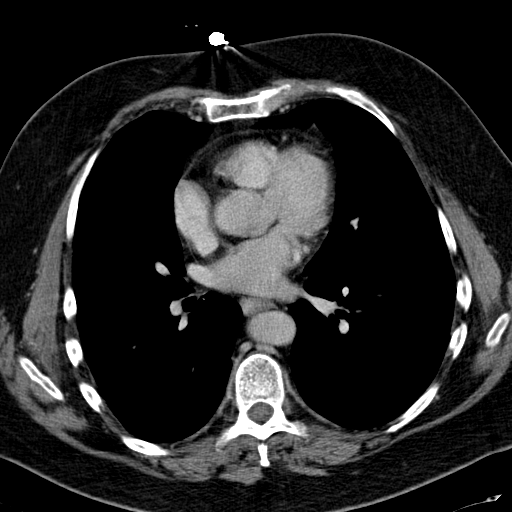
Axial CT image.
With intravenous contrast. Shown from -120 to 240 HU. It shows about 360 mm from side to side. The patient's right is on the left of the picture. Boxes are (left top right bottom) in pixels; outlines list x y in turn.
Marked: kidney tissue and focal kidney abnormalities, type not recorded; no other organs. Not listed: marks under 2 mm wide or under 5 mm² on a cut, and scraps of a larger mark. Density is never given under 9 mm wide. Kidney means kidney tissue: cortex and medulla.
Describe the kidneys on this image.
No kidney is on this slice, which lies about 12 cm above the level of the kidneys.